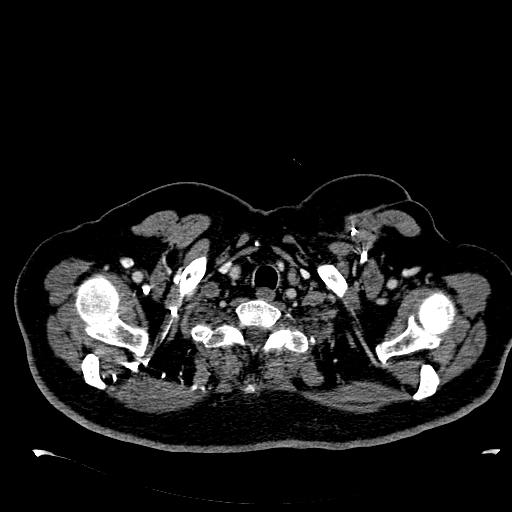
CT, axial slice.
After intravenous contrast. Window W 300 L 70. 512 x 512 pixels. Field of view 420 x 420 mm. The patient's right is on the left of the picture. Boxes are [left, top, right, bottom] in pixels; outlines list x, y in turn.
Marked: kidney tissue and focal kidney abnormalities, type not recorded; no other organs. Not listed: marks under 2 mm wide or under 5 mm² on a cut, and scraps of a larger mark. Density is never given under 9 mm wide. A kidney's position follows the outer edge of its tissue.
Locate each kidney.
The slice lies above the level of the kidneys, by about 27 cm; no kidney tissue is cut.
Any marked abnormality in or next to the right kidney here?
No.
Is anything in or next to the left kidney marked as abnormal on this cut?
No.